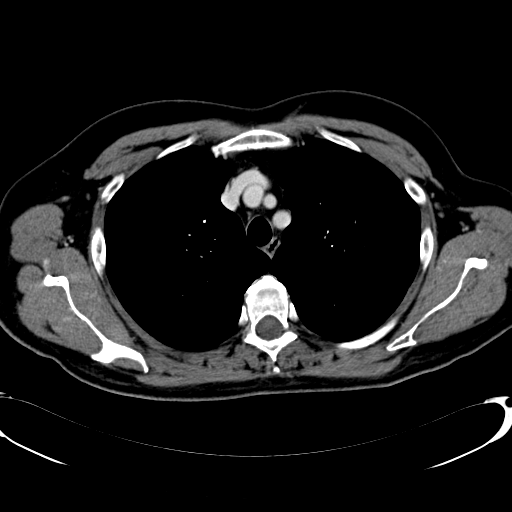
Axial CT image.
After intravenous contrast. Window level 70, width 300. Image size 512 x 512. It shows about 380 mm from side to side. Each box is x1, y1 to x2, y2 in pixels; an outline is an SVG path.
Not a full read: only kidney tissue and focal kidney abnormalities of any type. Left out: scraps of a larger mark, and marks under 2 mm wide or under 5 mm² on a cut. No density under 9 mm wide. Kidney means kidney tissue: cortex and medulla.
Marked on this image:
The slice lies above the level of the kidneys, by roughly 19 cm; no kidney tissue is cut.